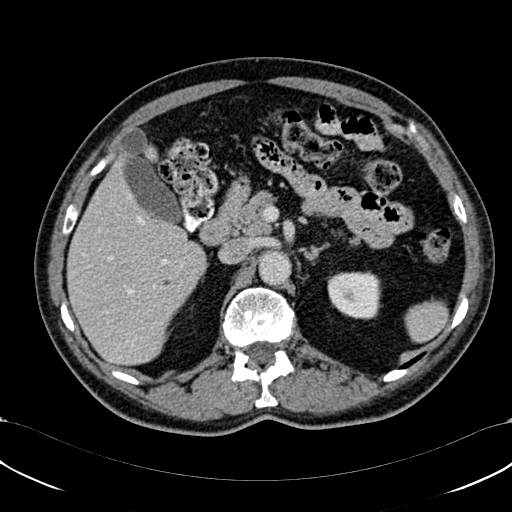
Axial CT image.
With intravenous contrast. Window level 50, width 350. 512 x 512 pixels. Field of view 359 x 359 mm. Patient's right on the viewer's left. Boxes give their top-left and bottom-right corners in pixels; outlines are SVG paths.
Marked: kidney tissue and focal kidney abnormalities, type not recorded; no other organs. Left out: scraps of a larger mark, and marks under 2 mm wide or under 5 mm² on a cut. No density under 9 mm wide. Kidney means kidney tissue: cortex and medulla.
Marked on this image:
The right kidney ends at about this level. Left kidney x1=326 y1=272 x2=381 y2=320, cut through its upper pole.
The left kidney shows no marked lesion here.